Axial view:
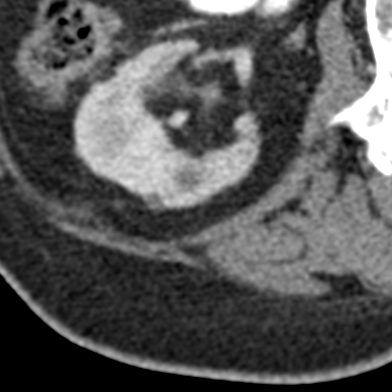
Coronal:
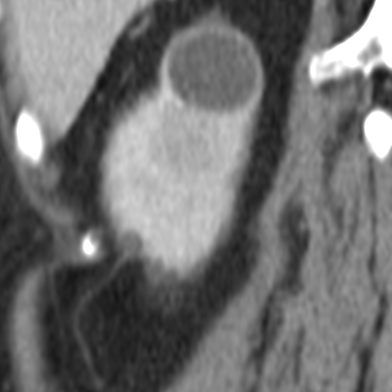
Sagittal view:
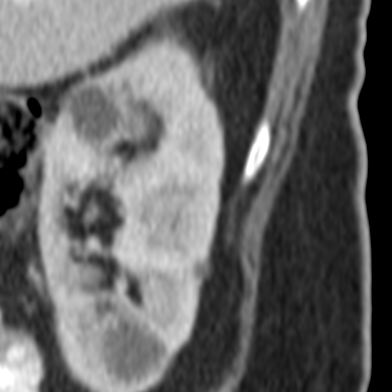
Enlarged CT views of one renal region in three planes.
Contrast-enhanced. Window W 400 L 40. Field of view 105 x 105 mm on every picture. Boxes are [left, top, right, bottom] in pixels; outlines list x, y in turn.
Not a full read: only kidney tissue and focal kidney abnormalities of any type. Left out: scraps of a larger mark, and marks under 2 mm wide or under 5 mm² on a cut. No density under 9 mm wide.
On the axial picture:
Right kidney [71, 35, 262, 213].
6 mm focal lesion of the right kidney, posterior part, at [143, 192, 167, 211].
The right kidney has a focal lesion of 6 mm, posteromedial part, outline [188, 168, 197, 170, 198, 175, 200, 177, 200, 181, 192, 189, 188, 189, 186, 187, 181, 187, 178, 184, 178, 175, 183, 170].
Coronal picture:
Right kidney tissue: outline [166, 65, 170, 66, 170, 75, 174, 87, 190, 105, 224, 110, 238, 106, 252, 97, 257, 99, 234, 188, 230, 216, 207, 256, 196, 268, 182, 277, 172, 273, 161, 277, 158, 274, 162, 266, 158, 263, 145, 261, 142, 243, 133, 232, 118, 236, 111, 216, 106, 190, 106, 157, 114, 138, 132, 109, 146, 100, 158, 85].
- Focal lesion of the right kidney, lateral part, 8 mm, outline [130, 231, 136, 232, 143, 242, 144, 255, 140, 257, 126, 258, 120, 256, 119, 253, 120, 251, 119, 242, 121, 238].
- Right renal focal lesion, at [144, 260, 166, 277]; smaller than 5 mm in this plane.
- 28 mm focal lesion of the right kidney, upper pole, outline [217, 18, 230, 19, 232, 26, 241, 37, 254, 42, 257, 52, 262, 58, 260, 72, 263, 87, 260, 92, 243, 105, 224, 111, 188, 105, 174, 89, 169, 75, 169, 47, 173, 42, 174, 31, 179, 28, 209, 23].
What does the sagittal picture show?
Right kidney tissue: outline [159, 36, 172, 36, 179, 43, 209, 89, 212, 101, 219, 110, 224, 134, 224, 171, 219, 187, 214, 242, 208, 262, 198, 266, 198, 273, 201, 277, 197, 288, 192, 334, 174, 363, 143, 391, 99, 391, 69, 366, 59, 336, 57, 314, 43, 264, 40, 236, 39, 211, 44, 181, 44, 151, 48, 131, 57, 115, 62, 111, 68, 112, 74, 125, 85, 139, 104, 139, 108, 131, 117, 125, 117, 108, 112, 98, 90, 85, 89, 79, 95, 77, 121, 57, 145, 48].
The right kidney has a focal lesion of 16 mm, anterior part, outline [90, 85, 96, 86, 110, 95, 118, 111, 117, 126, 110, 130, 107, 137, 103, 140, 84, 139, 74, 126, 72, 119, 62, 109, 64, 97, 73, 89].
The right kidney has a focal lesion of 16 mm, lower pole, outline [127, 319, 132, 319, 138, 323, 150, 339, 157, 341, 161, 345, 164, 353, 159, 364, 146, 369, 140, 378, 130, 381, 119, 378, 114, 373, 114, 367, 111, 363, 111, 349, 108, 345, 110, 332].
Focal lesion of the right kidney, at [158, 17, 177, 33]; only its edge is cut here.
Right renal focal lesion, at [194, 260, 212, 279]; under 5 mm on this cut.
Axial [143, 192, 167, 211], coronal [144, 260, 166, 277] and sagittal [194, 260, 212, 279] show the same focal lesion: right kidney, posterior part, at the junction of the lower pole and mid portion, 5 mm wide, 4 mm deep and 4 mm tall on these cuts.